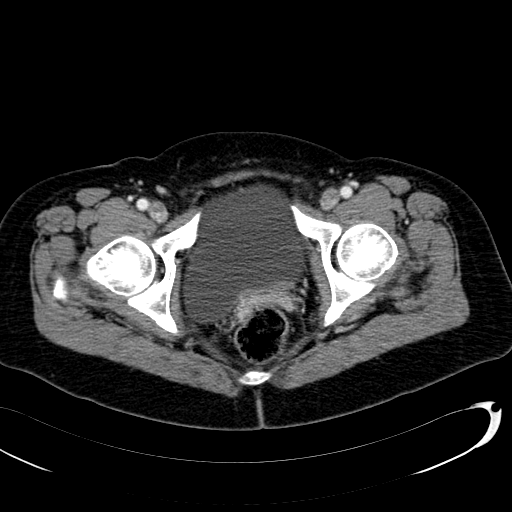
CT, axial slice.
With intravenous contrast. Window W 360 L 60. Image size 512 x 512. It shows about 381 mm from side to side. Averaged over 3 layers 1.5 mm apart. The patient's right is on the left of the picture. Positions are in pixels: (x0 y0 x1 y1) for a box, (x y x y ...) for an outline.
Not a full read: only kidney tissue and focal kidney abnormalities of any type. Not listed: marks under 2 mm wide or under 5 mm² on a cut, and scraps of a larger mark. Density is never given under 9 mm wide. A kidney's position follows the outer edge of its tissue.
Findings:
The slice lies below the level of the kidneys, by roughly 15 cm; no kidney tissue is cut.